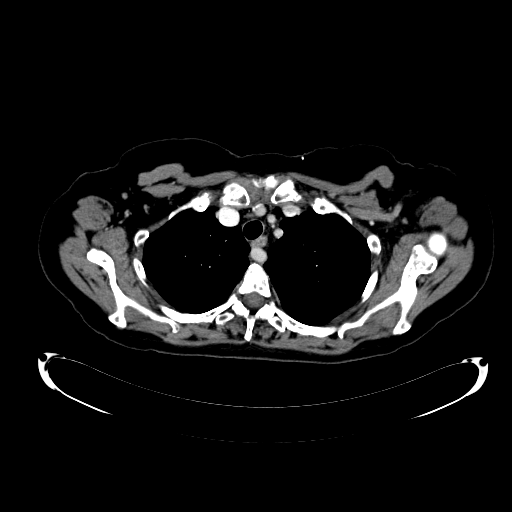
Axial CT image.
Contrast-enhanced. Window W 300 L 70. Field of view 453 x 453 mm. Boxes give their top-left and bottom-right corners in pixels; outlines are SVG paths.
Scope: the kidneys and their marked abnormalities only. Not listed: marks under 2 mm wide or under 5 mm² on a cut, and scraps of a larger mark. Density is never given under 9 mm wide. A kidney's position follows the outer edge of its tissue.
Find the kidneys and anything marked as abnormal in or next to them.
No kidney is on this slice, which lies roughly 23 cm above the level of the kidneys.